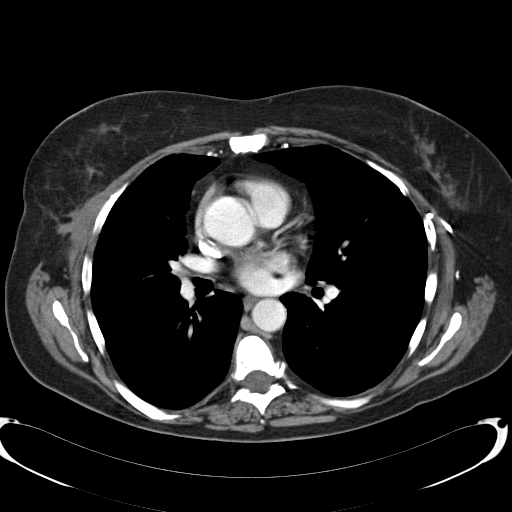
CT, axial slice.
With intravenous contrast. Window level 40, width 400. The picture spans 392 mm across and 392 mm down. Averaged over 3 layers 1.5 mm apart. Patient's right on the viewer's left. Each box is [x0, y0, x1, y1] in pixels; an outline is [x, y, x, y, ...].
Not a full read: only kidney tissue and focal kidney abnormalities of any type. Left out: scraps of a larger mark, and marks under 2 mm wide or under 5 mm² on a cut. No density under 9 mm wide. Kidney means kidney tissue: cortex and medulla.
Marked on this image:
This slice is roughly 15 cm above the level of the kidneys and shows no kidney.